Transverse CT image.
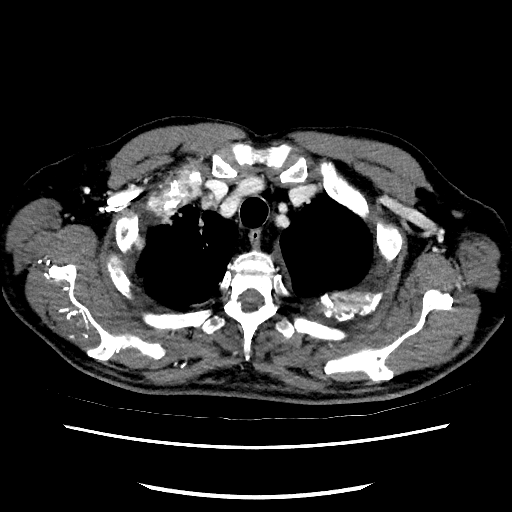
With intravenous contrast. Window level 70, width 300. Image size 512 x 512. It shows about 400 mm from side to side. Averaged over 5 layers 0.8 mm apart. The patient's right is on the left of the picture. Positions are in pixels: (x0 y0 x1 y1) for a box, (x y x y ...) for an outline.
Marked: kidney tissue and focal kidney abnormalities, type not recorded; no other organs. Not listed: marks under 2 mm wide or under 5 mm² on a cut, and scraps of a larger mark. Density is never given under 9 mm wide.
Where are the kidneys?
No kidney is on this slice, which lies about 21 cm above the level of the kidneys.
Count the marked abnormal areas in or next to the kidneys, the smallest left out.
None.